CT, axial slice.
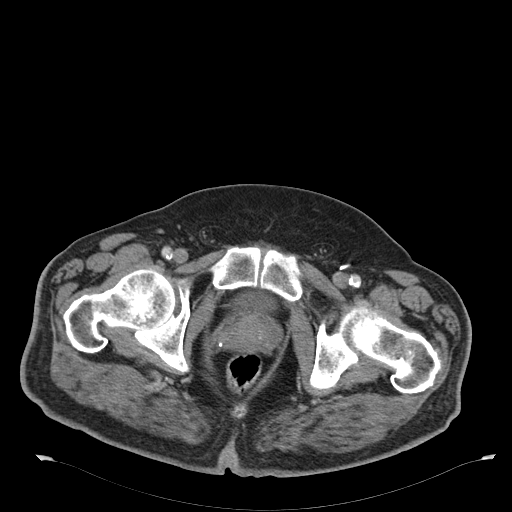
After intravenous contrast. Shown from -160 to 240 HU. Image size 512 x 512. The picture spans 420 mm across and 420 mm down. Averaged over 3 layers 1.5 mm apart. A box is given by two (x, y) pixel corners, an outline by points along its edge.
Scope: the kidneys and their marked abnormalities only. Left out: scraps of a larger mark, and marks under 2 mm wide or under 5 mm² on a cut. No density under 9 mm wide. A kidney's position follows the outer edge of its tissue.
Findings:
No kidney is on this slice, which lies about 21 cm below the level of the kidneys.